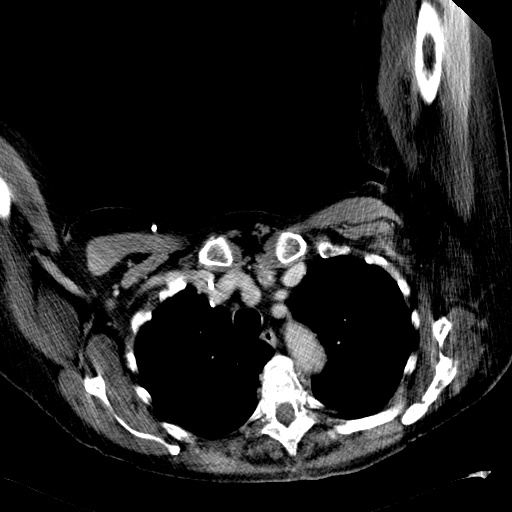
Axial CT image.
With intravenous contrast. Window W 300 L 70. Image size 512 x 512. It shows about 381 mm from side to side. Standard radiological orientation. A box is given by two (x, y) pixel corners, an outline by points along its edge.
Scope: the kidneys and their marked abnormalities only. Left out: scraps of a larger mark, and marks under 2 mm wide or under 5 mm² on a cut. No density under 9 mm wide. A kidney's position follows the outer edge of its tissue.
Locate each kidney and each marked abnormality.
This slice is about 17 cm above the level of the kidneys and shows no kidney.